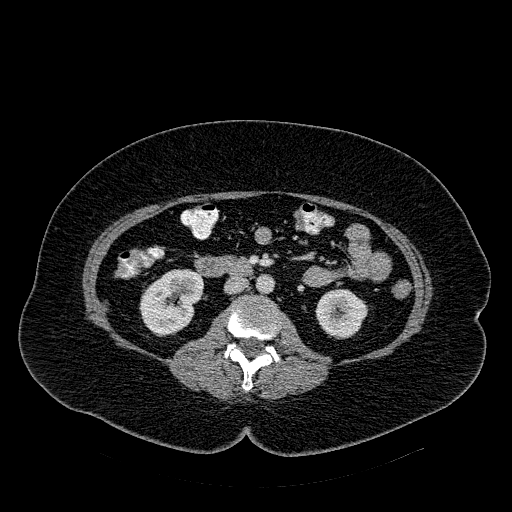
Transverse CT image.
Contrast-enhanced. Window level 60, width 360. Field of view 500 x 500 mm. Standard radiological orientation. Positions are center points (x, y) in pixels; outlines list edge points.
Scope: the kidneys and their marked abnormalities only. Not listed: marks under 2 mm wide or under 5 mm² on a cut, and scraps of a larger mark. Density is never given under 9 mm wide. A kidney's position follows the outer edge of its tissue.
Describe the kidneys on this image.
Right kidney tissue: outline (173, 270) (191, 270) (193, 273) (200, 276) (204, 284) (203, 293) (201, 298) (200, 297) (197, 302) (193, 304) (192, 319) (185, 326) (172, 333) (158, 334) (151, 330) (145, 321) (143, 321) (141, 312) (141, 300) (143, 299) (147, 291) (162, 276). Left kidney tissue: outline (337, 290) (347, 290) (348, 292) (352, 292) (351, 293) (355, 294) (354, 295) (359, 298) (367, 308) (366, 317) (359, 329) (352, 335) (344, 337) (335, 336) (328, 333) (321, 325) (316, 313) (317, 306) (319, 306) (321, 299) (331, 291), at the level of its lower pole.
No abnormality is recorded in either kidney on this cut.